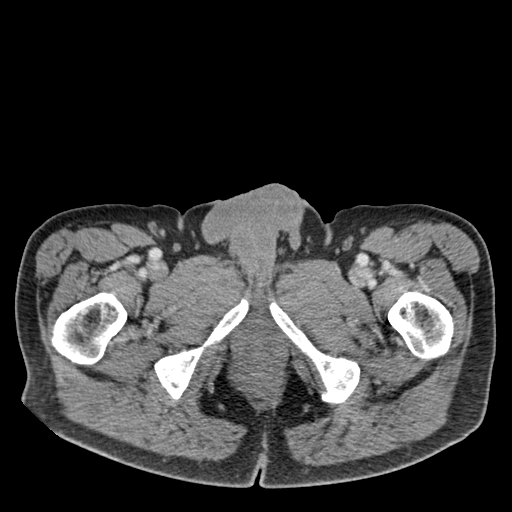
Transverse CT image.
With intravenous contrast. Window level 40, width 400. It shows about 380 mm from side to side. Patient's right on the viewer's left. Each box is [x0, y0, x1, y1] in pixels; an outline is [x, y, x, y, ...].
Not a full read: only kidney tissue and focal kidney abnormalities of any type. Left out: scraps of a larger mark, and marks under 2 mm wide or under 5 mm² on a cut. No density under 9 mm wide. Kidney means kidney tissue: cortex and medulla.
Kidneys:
This slice is about 21 cm below the level of the kidney and shows no kidney.